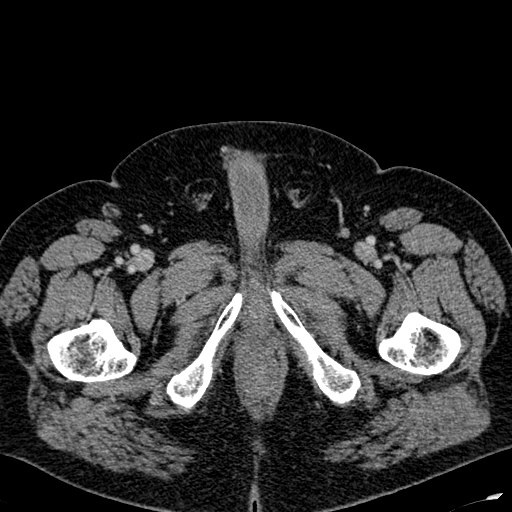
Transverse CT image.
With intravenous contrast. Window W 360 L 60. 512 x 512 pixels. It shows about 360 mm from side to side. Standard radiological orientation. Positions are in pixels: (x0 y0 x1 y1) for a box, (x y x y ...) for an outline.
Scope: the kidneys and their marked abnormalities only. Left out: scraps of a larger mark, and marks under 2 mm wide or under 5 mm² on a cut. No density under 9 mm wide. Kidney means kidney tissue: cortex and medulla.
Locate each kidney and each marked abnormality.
This slice is roughly 24 cm below the level of the kidneys and shows no kidney.